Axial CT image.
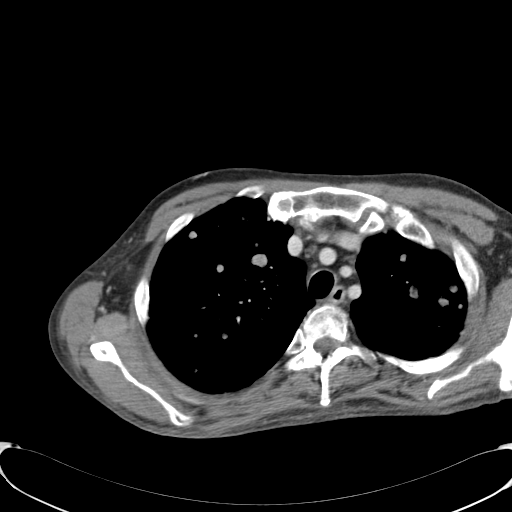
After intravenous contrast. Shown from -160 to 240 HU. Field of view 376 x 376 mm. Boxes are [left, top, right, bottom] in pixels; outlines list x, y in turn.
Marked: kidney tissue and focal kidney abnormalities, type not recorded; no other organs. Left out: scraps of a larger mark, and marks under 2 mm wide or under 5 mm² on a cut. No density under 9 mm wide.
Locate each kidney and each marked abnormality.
The slice lies above the level of the kidneys, by roughly 21 cm; no kidney tissue is cut.